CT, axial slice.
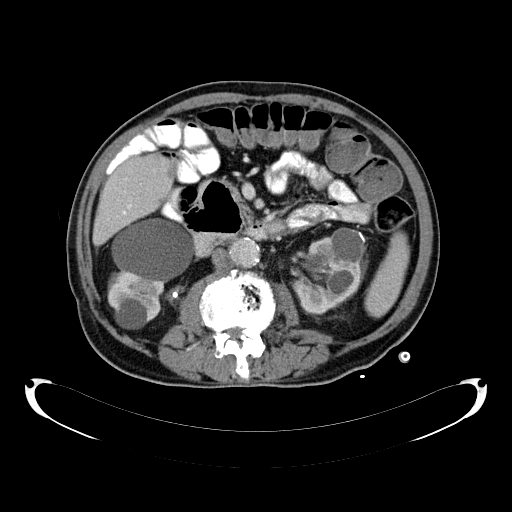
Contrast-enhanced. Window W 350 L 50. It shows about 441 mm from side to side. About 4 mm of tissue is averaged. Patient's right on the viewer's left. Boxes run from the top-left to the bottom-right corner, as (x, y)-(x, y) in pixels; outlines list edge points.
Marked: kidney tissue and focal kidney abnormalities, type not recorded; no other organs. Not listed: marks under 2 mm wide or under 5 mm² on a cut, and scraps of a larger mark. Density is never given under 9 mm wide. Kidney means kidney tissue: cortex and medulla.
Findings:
Right kidney tissue: outline (121, 271) (126, 271) (145, 279) (166, 280) (163, 285) (163, 293) (160, 295) (159, 312) (148, 322) (147, 309) (143, 304) (140, 303) (138, 299) (127, 297) (122, 298) (119, 302) (119, 309) (115, 311) (108, 302) (108, 291) (120, 281) (118, 272). Left kidney tissue: outline (331, 236) (333, 251) (335, 257) (339, 262) (352, 263) (361, 260) (361, 284) (358, 288) (357, 293) (356, 292) (351, 298) (339, 306) (325, 313) (310, 314) (301, 307) (298, 296) (293, 292) (292, 284) (294, 281) (301, 279) (307, 284) (322, 291) (324, 291) (329, 286) (332, 292) (336, 294) (340, 294) (352, 283) (354, 279) (354, 277) (348, 271) (342, 269) (335, 272) (327, 281) (330, 268) (328, 267) (322, 270) (324, 264) (324, 258) (319, 254) (307, 257) (310, 245) (313, 241) (323, 237), at the level of its interpolar region.
[{"finding": "lesion", "kidney": "right", "size": "18 x 10 mm", "density": "about 30 HU inside, darker than the nearby kidney tissue (about 125 HU)", "location": "(106, 270)-(121, 292)"},
{"finding": "lesion", "kidney": "right", "size": "72 x 55 mm", "density": "attenuation near 15 HU, near water density", "location": "outline (159, 217) (176, 224) (186, 230) (193, 239) (194, 255) (186, 270) (180, 276) (170, 280) (144, 279) (125, 271) (119, 270) (115, 265) (111, 255) (111, 247) (114, 238) (123, 229) (133, 223)"},
{"finding": "lesion", "kidney": "right", "site": "posterior part", "size": "31 x 29 mm", "density": "about 10 HU inside, close to water in density", "location": "outline (123, 297) (139, 299) (140, 302) (146, 306) (148, 311) (148, 317) (147, 324) (143, 328) (138, 330) (130, 330) (122, 328) (116, 323) (114, 313) (119, 308) (120, 305) (119, 301)"},
{"finding": "lesion", "kidney": "left", "site": "anteromedial part", "size": "15 x 12 mm", "density": "attenuation near 10 HU, close to water in density", "location": "(308, 253)-(325, 271)"},
{"finding": "lesion", "kidney": "left", "size": "24 x 19 mm", "density": "about 5 HU inside, close to water in density, hypodense to the adjacent parenchyma (95 HU)", "location": "outline (341, 269) (349, 271) (354, 276) (354, 280) (352, 284) (343, 293) (335, 294) (331, 292) (329, 288) (330, 287) (329, 287) (329, 280) (331, 275) (334, 272)"},
{"finding": "lesion", "kidney": "left", "site": "anterolateral part", "size": "32 x 30 mm", "density": "attenuation near 20 HU, close to water in density, darker than the nearby kidney tissue (about 85 HU)", "location": "outline (341, 227) (358, 231) (364, 241) (365, 253) (361, 259) (356, 262) (353, 263) (338, 262) (335, 258) (332, 248) (332, 234)"}]